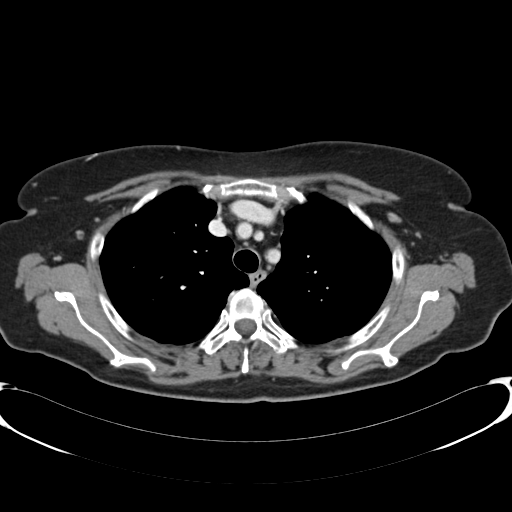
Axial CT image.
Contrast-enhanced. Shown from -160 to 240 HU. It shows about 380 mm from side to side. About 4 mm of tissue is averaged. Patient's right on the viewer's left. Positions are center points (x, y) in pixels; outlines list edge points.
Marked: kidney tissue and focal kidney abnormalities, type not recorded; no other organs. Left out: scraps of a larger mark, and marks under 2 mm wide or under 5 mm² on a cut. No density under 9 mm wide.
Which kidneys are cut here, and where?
No kidney is on this slice, which lies about 21 cm above the level of the kidney.
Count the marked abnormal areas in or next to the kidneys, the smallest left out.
None.